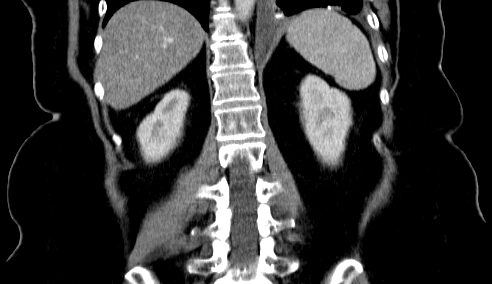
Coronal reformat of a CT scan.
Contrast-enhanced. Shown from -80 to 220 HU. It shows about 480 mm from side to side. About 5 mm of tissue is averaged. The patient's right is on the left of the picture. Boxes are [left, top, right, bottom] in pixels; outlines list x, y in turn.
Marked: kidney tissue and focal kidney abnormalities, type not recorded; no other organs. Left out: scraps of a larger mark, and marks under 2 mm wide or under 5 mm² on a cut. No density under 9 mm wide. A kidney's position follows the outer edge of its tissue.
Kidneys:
The right renal parenchyma is at [136, 88, 190, 163]. The left renal parenchyma is at [298, 73, 353, 165].
No focal abnormality is marked in either kidney on this image.